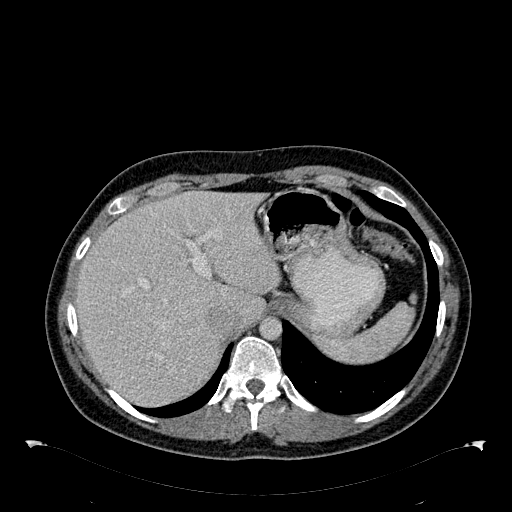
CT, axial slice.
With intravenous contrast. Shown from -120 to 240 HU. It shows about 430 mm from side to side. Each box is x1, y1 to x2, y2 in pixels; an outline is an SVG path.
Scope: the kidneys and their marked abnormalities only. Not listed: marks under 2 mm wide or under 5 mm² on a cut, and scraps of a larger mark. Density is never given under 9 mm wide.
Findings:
The slice lies above the level of the kidneys, by roughly 3 cm; no kidney tissue is cut.